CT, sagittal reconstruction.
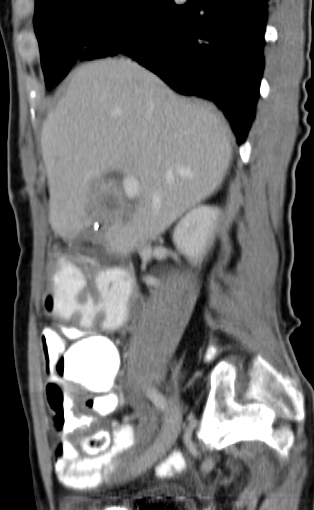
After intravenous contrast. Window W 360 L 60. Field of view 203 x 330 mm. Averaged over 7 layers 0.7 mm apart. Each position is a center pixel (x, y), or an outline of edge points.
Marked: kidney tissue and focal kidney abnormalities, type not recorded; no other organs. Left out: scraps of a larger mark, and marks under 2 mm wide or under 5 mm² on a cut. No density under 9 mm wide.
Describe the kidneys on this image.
Right kidney tissue: outline (199, 205) (214, 206) (219, 211) (220, 216) (211, 245) (202, 258) (194, 258) (192, 256) (186, 256) (177, 250) (173, 235) (177, 223) (180, 219).
No focal lesion is recorded in the right kidney on this cut.